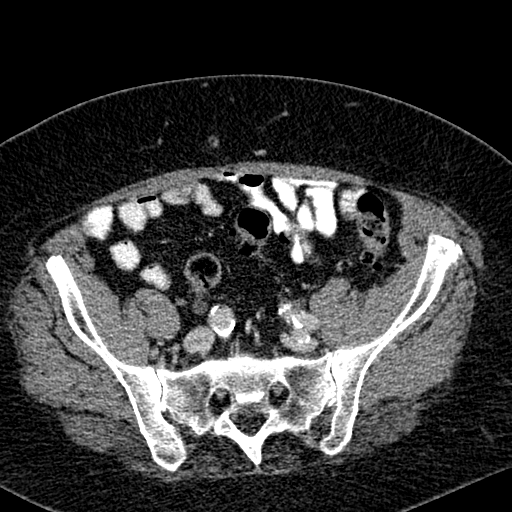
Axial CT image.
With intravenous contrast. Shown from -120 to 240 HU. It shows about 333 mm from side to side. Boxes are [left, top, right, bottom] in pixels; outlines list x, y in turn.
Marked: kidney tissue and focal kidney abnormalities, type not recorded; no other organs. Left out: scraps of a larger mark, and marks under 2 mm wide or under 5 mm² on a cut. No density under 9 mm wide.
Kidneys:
The slice lies below the level of the kidneys, by about 7 cm; no kidney tissue is cut.